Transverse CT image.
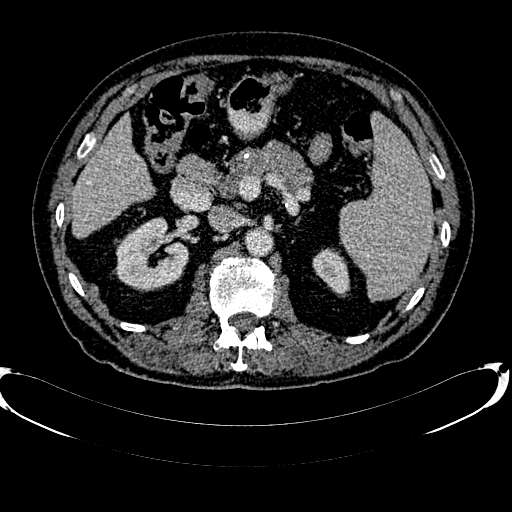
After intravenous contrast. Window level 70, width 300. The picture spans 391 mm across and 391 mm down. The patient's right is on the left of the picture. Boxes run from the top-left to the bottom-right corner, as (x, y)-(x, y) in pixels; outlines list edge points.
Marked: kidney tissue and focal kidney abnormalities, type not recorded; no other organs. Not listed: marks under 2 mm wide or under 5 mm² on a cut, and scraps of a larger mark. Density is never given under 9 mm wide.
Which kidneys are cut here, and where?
The right renal parenchyma is at (115, 217)-(191, 291). Left kidney tissue: (311, 247)-(352, 297), at the level of its upper pole.
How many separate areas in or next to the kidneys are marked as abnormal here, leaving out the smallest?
None.
No abnormality is recorded in either kidney on this cut.